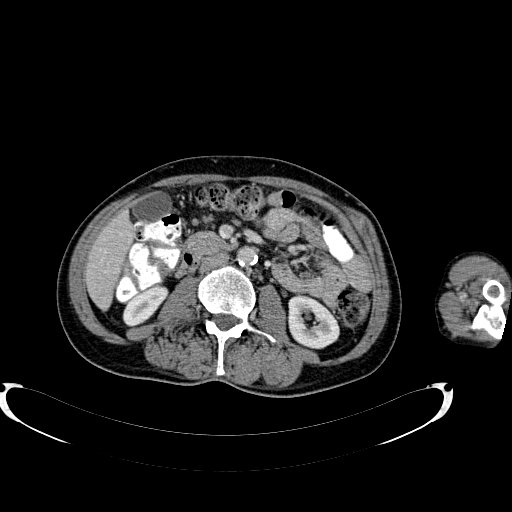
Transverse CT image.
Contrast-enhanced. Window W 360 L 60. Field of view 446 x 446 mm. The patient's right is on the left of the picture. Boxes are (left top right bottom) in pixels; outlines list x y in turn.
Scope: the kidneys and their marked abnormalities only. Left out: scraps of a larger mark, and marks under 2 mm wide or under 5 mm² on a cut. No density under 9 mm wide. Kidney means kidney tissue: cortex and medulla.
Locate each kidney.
Right kidney (121 285 170 328), at the level of its lower pole. Left kidney (287 294 341 351), at the level of its lower pole.
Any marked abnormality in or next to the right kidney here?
No. No lesion is recorded in the right kidney on this cut.
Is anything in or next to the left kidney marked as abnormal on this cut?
No. No lesion is recorded in the left kidney on this cut.